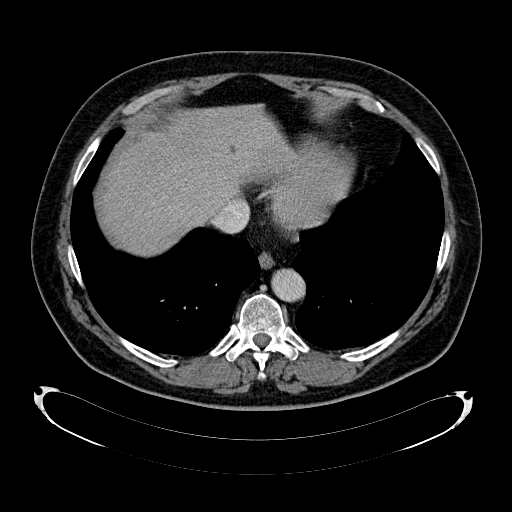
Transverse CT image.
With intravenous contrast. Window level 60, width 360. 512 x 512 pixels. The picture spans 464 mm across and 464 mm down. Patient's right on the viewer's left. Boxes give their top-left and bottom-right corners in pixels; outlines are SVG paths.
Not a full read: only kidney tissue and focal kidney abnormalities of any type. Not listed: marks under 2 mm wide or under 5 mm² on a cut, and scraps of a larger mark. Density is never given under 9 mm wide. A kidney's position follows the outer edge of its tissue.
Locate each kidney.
The slice lies above the level of the kidneys, by about 6 cm; no kidney tissue is cut.
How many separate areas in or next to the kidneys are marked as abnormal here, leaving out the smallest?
None.